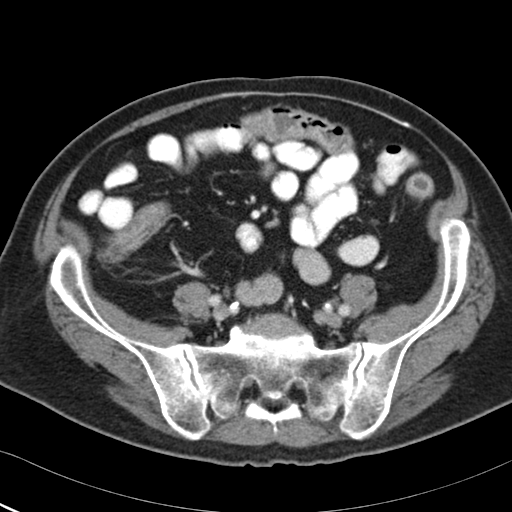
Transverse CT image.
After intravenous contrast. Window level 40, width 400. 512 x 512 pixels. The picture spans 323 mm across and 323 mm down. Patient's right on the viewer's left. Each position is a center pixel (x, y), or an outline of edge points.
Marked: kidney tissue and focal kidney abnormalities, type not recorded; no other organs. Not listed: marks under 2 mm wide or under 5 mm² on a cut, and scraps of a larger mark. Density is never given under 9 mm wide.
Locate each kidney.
The slice lies below the level of the kidneys, by roughly 7 cm; no kidney tissue is cut.
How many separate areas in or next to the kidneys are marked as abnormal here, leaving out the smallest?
None.